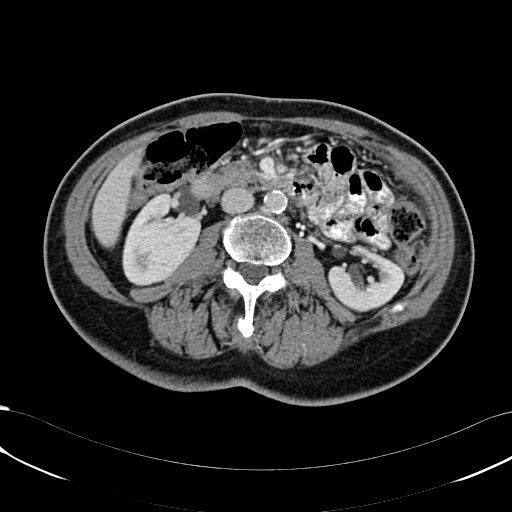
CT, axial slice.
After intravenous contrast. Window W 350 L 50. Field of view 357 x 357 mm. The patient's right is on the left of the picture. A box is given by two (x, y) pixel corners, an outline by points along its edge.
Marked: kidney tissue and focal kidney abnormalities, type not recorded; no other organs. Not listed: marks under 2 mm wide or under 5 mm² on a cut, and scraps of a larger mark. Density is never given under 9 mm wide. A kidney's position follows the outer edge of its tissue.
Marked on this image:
The right renal parenchyma is at (121, 192)-(203, 286); the slice crosses its interpolar region. Left kidney tissue: (326, 252)-(405, 313), cut through its interpolar region.
No focal abnormality is marked in either kidney on this image.